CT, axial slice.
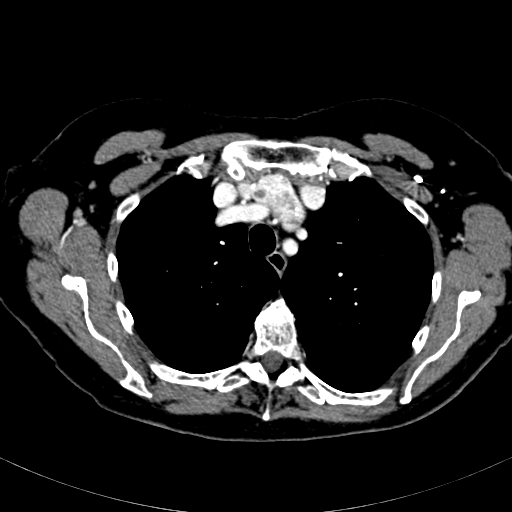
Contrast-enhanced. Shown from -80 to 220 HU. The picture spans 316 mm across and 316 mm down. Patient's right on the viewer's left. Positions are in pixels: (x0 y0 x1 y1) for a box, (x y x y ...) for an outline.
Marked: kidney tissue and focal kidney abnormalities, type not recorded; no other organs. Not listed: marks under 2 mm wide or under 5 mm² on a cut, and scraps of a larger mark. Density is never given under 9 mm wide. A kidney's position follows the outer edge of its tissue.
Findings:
No kidney is on this slice, which lies about 15 cm above the level of the kidneys.